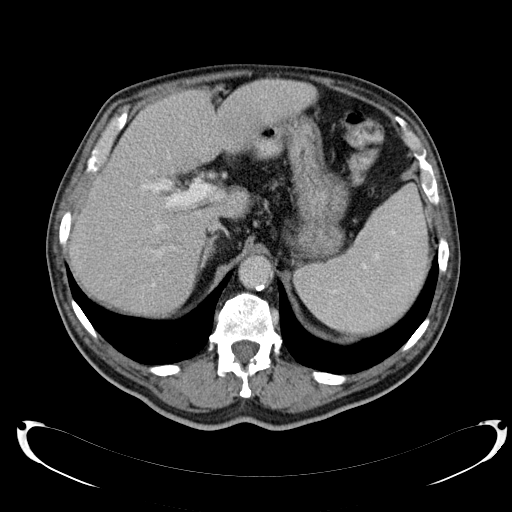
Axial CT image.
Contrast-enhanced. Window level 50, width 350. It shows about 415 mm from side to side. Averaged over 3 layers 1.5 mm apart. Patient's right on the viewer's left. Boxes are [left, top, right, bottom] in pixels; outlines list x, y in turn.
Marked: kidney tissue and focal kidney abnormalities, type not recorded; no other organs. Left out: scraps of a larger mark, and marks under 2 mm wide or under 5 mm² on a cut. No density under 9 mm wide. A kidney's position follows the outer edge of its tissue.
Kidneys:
The slice lies above the level of the kidneys, by roughly 3 cm; no kidney tissue is cut.